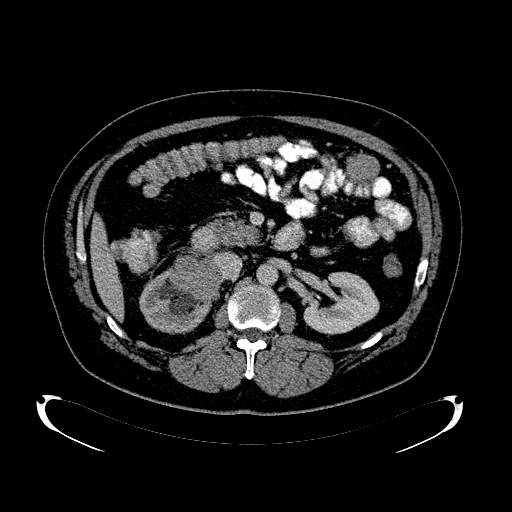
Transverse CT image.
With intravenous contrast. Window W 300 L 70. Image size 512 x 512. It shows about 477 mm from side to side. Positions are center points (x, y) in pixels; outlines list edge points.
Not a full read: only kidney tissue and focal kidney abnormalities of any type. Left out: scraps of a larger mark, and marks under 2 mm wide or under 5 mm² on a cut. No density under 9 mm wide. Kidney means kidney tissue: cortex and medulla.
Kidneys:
Right kidney tissue: in two parts, outline (175, 260) (175, 268) (184, 276) (184, 279) (180, 282) (181, 287) (171, 281) (162, 290) (162, 295) (166, 299) (170, 299) (171, 301) (172, 311) (176, 314) (182, 315) (191, 311) (203, 300) (211, 301) (212, 304) (205, 318) (196, 327) (189, 331) (183, 332) (167, 332) (156, 328) (147, 321) (147, 318) (140, 309) (141, 295) (149, 282) (153, 278) (170, 268) and outline (210, 257) (213, 259) (214, 262) (221, 270) (221, 282) (217, 280) (219, 277) (215, 274) (217, 272) (216, 271) (212, 270) (209, 266) (199, 266) (195, 262) (195, 260) (200, 261), cut through its interpolar region. Left kidney tissue: outline (334, 272) (349, 272) (351, 274) (355, 274) (363, 278) (371, 288) (373, 293) (376, 295) (376, 299) (379, 302) (380, 309) (378, 313) (369, 322) (357, 326) (349, 331) (343, 333) (324, 333) (314, 329) (305, 320) (304, 313) (306, 309) (312, 307) (332, 307) (333, 307) (331, 304) (341, 296) (341, 292) (337, 288) (331, 286) (327, 278), at the level of its interpolar region.
Lesion of the right kidney, anteromedial part, 52 mm, outline (180, 255) (191, 255) (192, 258) (190, 259) (200, 266) (210, 266) (203, 267) (212, 268) (213, 270) (217, 271) (213, 273) (219, 276) (215, 279) (219, 281) (219, 289) (215, 292) (215, 297) (213, 300) (206, 301) (200, 299) (193, 293) (181, 289) (180, 281) (184, 281) (185, 281) (182, 280) (185, 278) (175, 269) (176, 259) (181, 258) (177, 257); average density 65 HU, close to the kidney tissue beside it (about 60 HU).
The left kidney shows no marked lesion here.